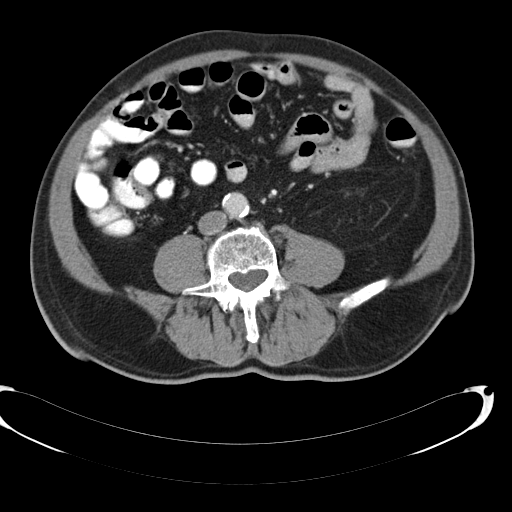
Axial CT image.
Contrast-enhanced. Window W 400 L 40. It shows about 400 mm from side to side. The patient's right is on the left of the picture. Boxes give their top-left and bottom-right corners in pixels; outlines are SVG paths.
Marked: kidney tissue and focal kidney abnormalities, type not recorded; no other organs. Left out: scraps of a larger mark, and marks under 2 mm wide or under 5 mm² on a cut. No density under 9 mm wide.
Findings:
The slice lies below the level of the kidney, by less than 3 cm; no kidney tissue is cut.